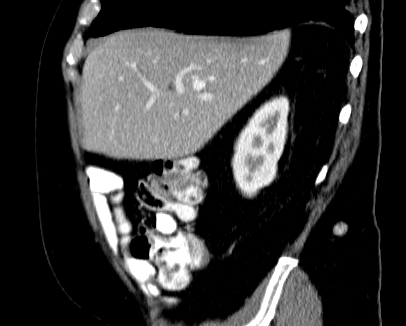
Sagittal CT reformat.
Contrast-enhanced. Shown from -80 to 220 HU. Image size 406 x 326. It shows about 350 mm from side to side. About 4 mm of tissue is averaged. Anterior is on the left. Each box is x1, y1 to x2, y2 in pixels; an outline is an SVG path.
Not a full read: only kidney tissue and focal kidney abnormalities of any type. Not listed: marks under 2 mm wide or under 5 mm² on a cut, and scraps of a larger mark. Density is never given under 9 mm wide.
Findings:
Right kidney tissue: outline M282 96L288 99L289 103V113L287 118V136L283 146L281 157L276 167L274 179L271 183L262 187L254 194L247 195L243 193L237 185L235 174L233 171V158L236 152V144L238 138L257 110L267 102Z.
The right kidney shows no marked focal lesion here.